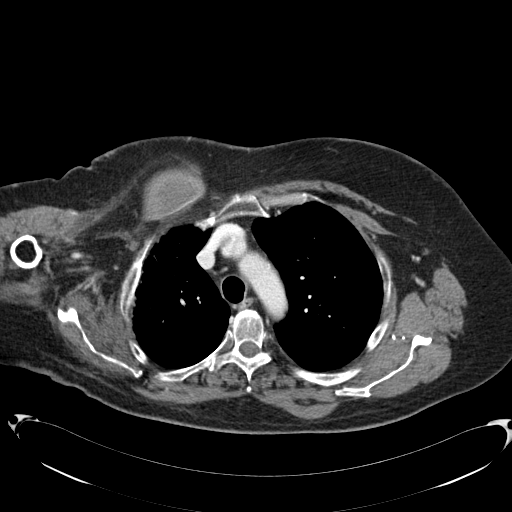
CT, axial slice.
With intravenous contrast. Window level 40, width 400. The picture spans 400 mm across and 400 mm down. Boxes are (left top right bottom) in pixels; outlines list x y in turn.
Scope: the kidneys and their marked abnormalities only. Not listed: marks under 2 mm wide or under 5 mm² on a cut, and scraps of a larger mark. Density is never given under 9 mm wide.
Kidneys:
The slice lies above the level of the kidneys, by roughly 20 cm; no kidney tissue is cut.